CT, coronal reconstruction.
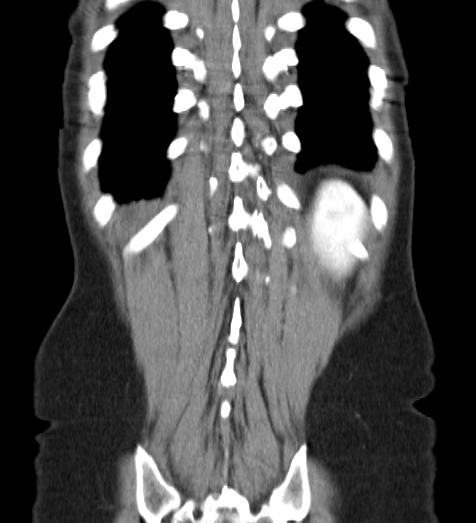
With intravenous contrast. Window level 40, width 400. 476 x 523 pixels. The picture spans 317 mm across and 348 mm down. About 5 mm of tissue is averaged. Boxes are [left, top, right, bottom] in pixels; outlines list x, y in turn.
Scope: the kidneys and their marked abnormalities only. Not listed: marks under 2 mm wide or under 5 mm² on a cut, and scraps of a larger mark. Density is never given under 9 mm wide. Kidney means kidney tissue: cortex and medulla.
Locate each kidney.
The right kidney is not seen on this cut. Left kidney [310, 178, 368, 273].
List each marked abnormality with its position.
The left kidney shows no marked abnormality here.